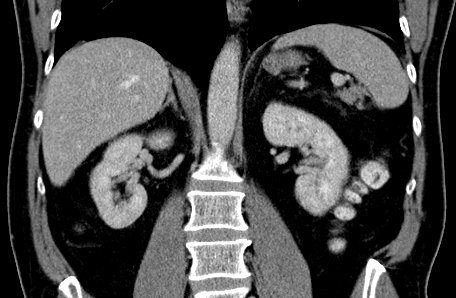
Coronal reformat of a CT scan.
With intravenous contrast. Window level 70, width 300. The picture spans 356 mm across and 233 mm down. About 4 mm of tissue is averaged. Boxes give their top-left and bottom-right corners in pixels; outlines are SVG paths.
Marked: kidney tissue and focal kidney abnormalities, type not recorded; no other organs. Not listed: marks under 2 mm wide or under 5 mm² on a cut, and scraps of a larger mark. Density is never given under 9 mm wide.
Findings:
Right kidney tissue: in two parts, outline M128 134H140L144 138V142L129 164L125 178L118 179L114 184V202L116 204H120L126 201L131 196L130 190L135 187H141L145 189L147 194V203L141 215L131 225L126 228H112L106 224L102 219L96 203L91 195V174L93 169L99 163L109 146L114 141Z and outline M153 133H168L170 134L172 139L170 145L166 148L155 149L151 147L150 144L146 139Z. The left renal parenchyma is at x1=261 y1=101 x2=351 y2=218.
No focal lesion is recorded in either kidney on this cut.